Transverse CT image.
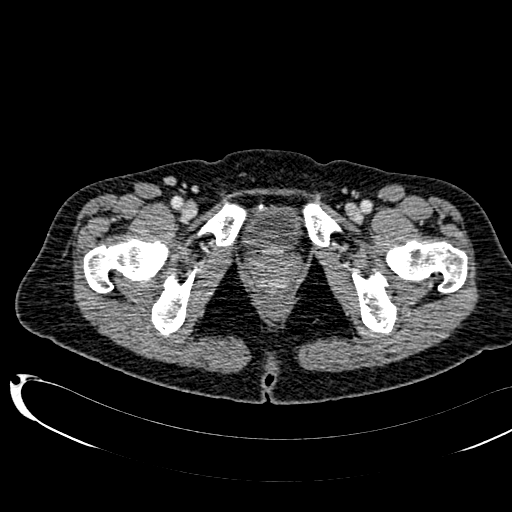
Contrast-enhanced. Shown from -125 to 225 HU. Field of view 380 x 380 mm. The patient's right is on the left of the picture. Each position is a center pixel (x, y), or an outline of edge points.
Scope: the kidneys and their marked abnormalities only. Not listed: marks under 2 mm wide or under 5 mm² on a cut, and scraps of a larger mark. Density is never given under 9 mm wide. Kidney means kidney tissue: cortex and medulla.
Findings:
The slice lies below the level of the kidneys, by about 18 cm; no kidney tissue is cut.